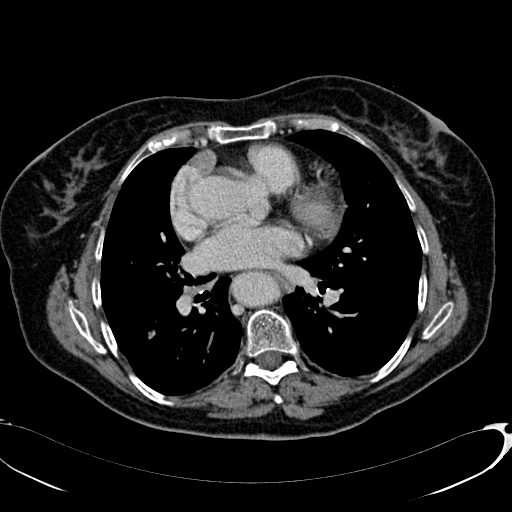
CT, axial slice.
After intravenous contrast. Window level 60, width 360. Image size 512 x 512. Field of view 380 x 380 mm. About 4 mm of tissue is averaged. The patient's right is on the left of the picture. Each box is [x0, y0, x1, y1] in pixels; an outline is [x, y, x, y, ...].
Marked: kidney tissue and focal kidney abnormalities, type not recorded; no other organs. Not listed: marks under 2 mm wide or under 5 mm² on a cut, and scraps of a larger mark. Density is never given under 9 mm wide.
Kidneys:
This slice is about 12 cm above the level of the kidneys and shows no kidney.